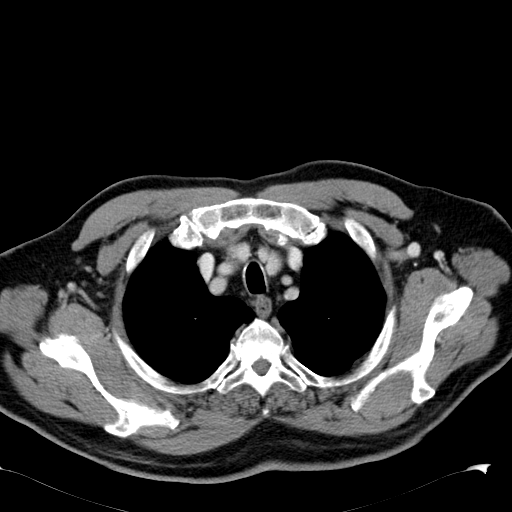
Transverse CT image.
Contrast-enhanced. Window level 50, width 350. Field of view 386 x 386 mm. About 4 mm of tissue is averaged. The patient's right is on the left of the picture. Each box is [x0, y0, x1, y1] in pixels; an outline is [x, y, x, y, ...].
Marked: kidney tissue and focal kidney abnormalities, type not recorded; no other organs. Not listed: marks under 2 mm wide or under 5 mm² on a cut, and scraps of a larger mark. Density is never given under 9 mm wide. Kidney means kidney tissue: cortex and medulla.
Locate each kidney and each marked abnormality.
This slice is about 28 cm above the level of the kidney and shows no kidney.